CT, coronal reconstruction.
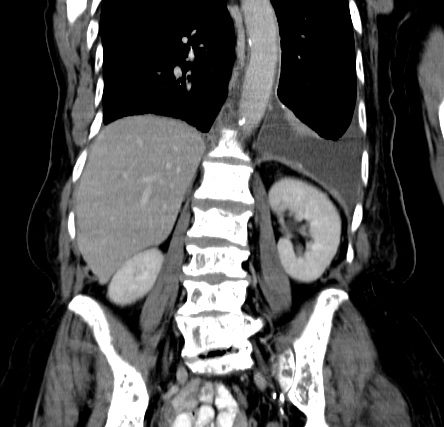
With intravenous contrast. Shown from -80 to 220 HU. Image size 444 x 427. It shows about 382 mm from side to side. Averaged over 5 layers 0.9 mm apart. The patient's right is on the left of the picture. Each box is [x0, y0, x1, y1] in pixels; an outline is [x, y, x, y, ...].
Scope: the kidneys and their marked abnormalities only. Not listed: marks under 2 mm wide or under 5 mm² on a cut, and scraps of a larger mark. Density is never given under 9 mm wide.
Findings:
Right kidney tissue: [105, 245, 166, 308]. Left kidney [266, 176, 343, 284].
No focal abnormality is marked in either kidney on this image.